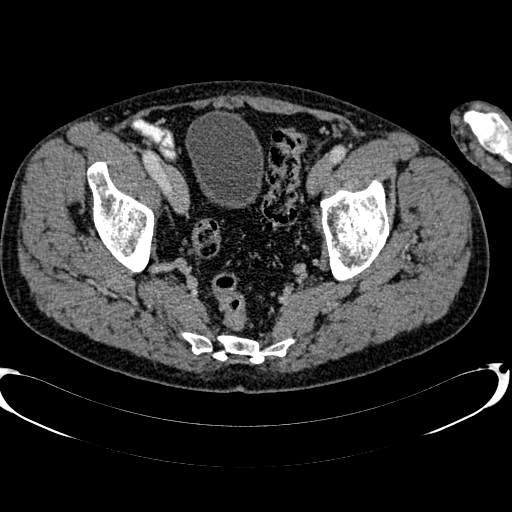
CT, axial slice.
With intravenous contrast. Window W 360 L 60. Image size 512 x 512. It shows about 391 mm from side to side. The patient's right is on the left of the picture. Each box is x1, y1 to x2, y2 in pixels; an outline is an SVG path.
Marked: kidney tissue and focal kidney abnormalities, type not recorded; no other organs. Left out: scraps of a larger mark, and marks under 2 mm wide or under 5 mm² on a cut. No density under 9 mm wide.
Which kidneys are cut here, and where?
No kidney is on this slice, which lies about 13 cm below the level of the kidneys.
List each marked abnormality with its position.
None.